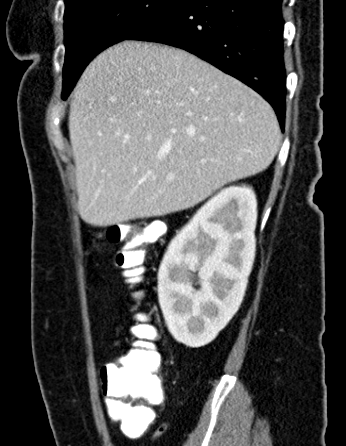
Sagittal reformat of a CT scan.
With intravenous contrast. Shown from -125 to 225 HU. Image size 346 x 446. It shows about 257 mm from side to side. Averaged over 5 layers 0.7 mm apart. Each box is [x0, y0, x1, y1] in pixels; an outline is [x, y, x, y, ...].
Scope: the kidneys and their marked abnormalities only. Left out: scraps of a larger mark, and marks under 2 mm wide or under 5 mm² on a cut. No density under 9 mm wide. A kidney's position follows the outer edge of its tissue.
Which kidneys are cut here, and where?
Right kidney tissue: [155, 182, 260, 350].
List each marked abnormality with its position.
No focal abnormality is marked in the right kidney on this image.